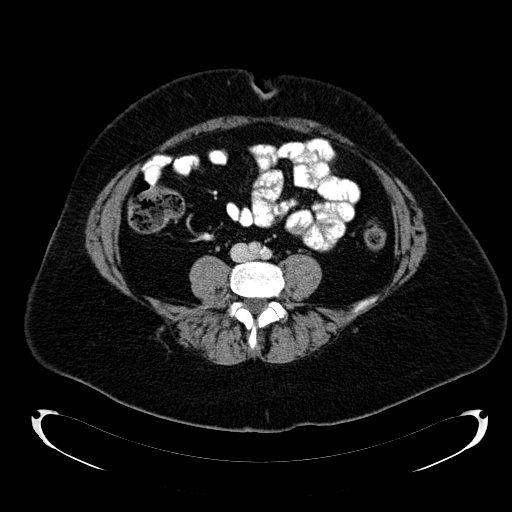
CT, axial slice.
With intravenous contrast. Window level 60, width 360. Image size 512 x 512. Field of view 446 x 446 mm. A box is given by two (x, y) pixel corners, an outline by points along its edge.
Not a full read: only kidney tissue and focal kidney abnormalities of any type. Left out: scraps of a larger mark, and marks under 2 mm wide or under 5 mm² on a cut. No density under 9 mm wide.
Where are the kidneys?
The slice lies below the level of the kidneys, by less than 3 cm; no kidney tissue is cut.
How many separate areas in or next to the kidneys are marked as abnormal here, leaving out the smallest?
None.